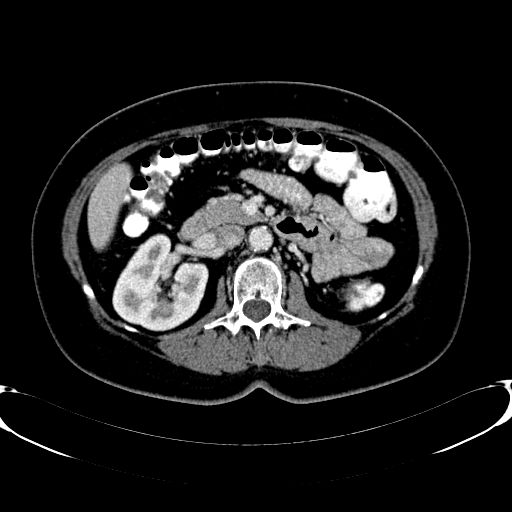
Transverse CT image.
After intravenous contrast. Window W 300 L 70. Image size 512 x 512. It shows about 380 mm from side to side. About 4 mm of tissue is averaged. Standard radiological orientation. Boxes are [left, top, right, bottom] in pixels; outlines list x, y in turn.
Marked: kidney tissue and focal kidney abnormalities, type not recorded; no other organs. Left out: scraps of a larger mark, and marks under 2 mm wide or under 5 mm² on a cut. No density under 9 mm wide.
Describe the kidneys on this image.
Right kidney tissue: outline [157, 234, 164, 235, 171, 239, 171, 248, 169, 255, 162, 265, 161, 275, 154, 290, 154, 299, 159, 304, 167, 304, 176, 296, 175, 290, 180, 285, 180, 284, 176, 281, 175, 273, 182, 263, 189, 261, 192, 263, 202, 263, 208, 269, 207, 288, 202, 301, 196, 311, 185, 322, 167, 331, 151, 331, 143, 327, 128, 323, 115, 313, 112, 304, 112, 293, 115, 288, 116, 282, 126, 264, 137, 249, 145, 241]; the slice crosses its interpolar region. There is no left kidney.
No abnormality is recorded in the right kidney on this cut.